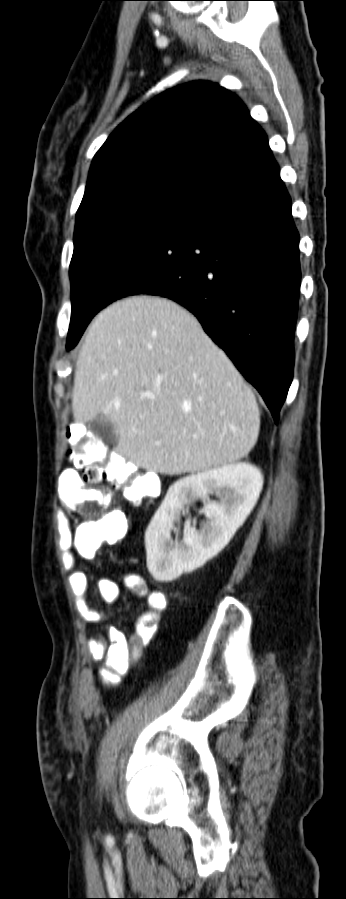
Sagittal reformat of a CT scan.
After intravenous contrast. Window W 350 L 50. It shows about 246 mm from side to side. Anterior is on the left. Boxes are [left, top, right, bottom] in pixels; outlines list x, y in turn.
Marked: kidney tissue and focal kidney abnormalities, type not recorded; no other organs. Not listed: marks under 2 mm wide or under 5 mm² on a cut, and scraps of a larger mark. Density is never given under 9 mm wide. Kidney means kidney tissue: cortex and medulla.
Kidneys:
The right renal parenchyma is at [144, 461, 265, 584].
No focal abnormality is marked in the right kidney on this image.